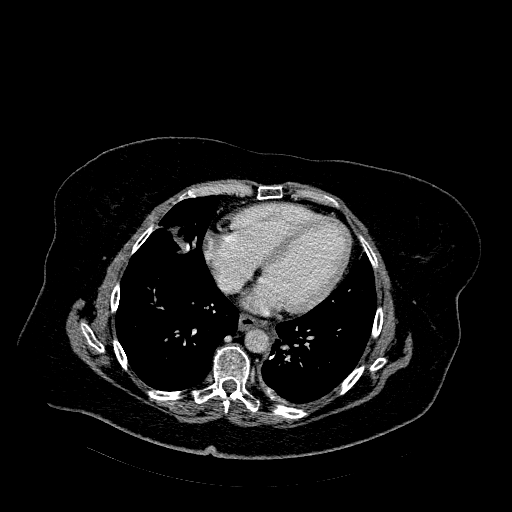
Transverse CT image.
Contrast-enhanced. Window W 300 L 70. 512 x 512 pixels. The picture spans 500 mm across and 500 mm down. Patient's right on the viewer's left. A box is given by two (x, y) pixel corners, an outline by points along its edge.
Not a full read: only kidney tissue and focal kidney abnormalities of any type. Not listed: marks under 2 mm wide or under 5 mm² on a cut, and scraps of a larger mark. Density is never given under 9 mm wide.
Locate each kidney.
This slice is roughly 10 cm above the level of the kidneys and shows no kidney.
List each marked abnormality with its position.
None.